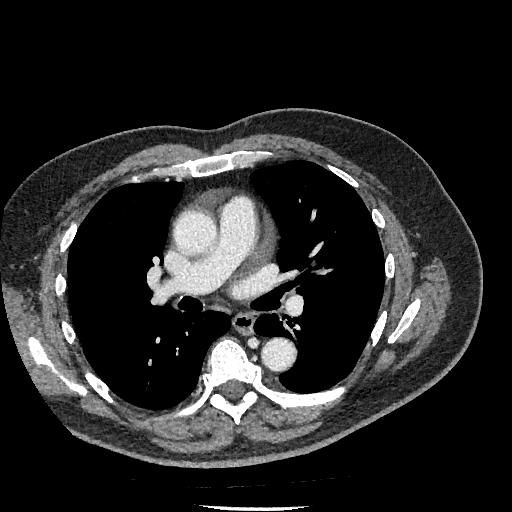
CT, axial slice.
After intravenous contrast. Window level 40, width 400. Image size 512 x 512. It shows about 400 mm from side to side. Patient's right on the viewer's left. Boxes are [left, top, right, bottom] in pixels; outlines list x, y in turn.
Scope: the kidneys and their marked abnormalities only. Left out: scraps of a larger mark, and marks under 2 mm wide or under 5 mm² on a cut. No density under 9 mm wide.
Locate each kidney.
No kidney is on this slice, which lies roughly 12 cm above the level of the kidney.
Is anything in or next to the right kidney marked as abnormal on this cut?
No.
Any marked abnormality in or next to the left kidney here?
No.